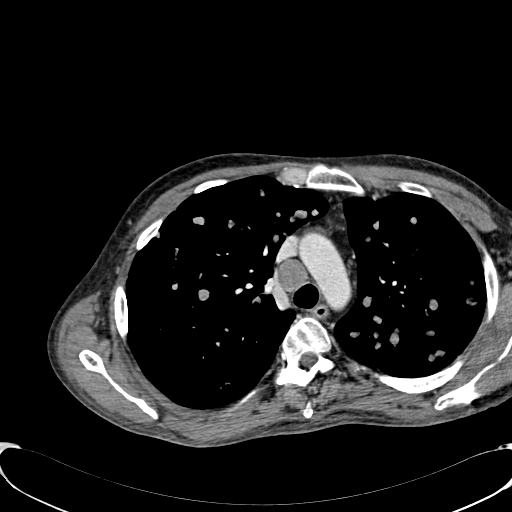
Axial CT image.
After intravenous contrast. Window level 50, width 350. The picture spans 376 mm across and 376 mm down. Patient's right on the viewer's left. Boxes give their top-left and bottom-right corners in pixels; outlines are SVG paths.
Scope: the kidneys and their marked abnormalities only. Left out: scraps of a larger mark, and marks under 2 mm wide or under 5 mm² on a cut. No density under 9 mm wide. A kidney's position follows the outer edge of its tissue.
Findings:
This slice is about 18 cm above the level of the kidneys and shows no kidney.